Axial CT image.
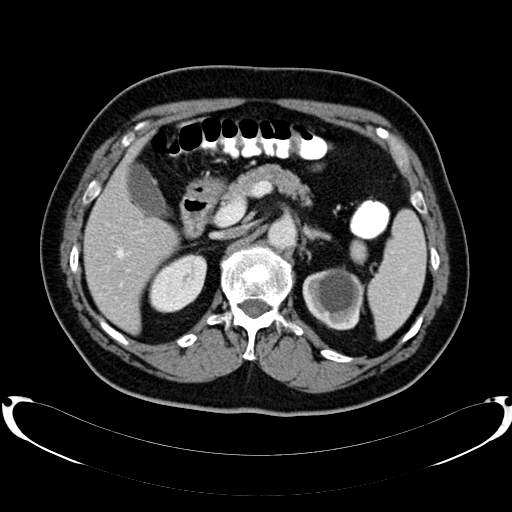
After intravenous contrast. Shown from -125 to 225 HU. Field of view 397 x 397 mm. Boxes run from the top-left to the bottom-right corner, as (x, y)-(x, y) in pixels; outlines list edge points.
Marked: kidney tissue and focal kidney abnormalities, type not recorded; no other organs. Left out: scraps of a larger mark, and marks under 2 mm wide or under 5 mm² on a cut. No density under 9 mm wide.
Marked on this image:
The right renal parenchyma is at (149, 254)-(209, 314); the slice crosses its upper pole. The left renal parenchyma is at (301, 269)-(364, 332), cut through its upper pole.
No focal abnormality is marked in either kidney on this image.